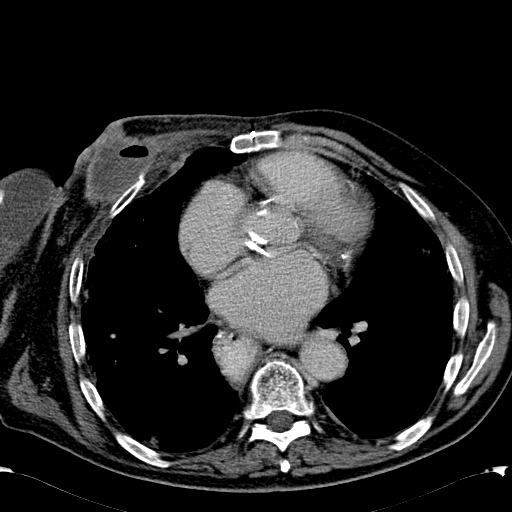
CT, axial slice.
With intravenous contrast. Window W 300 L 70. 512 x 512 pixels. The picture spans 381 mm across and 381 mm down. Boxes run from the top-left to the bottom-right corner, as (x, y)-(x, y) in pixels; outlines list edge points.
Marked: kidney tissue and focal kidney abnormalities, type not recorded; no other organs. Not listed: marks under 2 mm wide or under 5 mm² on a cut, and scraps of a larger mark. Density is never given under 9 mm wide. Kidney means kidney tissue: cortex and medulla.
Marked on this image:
No kidney is on this slice, which lies roughly 11 cm above the level of the kidneys.